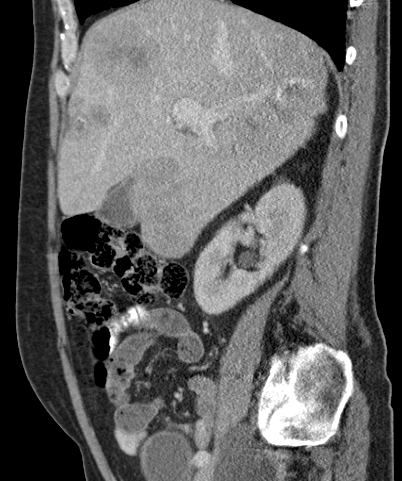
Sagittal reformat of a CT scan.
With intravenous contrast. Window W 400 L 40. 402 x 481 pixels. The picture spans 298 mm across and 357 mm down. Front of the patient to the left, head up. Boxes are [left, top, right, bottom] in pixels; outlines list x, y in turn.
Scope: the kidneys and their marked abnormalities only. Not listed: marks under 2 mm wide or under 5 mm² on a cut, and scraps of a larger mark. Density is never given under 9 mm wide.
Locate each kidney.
The right renal parenchyma is at [192, 181, 308, 316].
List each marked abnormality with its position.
None to list on this cut.